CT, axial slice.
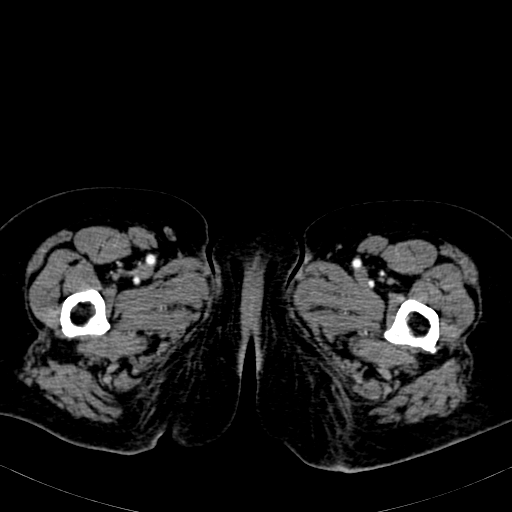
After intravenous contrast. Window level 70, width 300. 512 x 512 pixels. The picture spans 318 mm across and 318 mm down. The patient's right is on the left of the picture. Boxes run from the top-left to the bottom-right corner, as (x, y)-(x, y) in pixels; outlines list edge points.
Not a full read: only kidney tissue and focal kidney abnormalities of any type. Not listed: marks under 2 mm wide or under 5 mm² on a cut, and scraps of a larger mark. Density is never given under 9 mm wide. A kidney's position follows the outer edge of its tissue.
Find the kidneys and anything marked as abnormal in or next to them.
The slice lies below the level of the kidneys, by about 26 cm; no kidney tissue is cut.